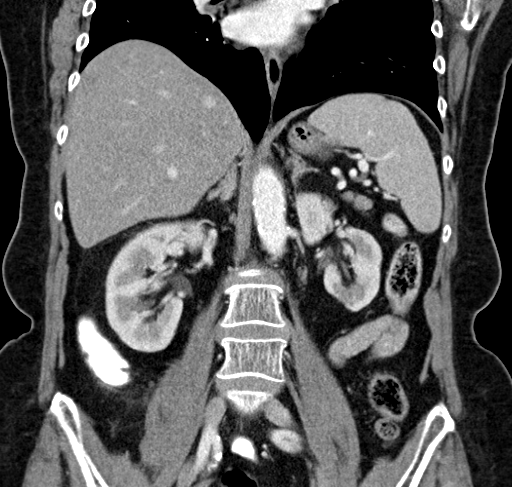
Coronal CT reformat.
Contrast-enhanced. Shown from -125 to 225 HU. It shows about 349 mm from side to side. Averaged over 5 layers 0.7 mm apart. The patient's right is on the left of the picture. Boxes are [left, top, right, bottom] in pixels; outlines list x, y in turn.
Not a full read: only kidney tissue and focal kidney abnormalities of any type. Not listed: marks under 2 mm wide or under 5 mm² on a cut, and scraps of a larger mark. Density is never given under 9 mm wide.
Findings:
Right kidney tissue: [104, 221, 205, 354]. Left kidney tissue: in two parts, outline [301, 195, 319, 196, 329, 202, 332, 207, 331, 219, 324, 233, 321, 238, 313, 245, 309, 245, 304, 240, 296, 211, 296, 201, 298, 197] and outline [349, 228, 360, 228, 368, 232, 376, 240, 382, 254, 380, 266, 380, 284, 377, 294, 368, 305, 357, 312, 350, 311, 326, 289, 326, 286, 324, 284, 324, 273, 329, 265, 336, 266, 337, 271, 342, 279, 342, 282, 346, 286, 350, 286, 355, 281, 355, 274, 351, 266, 351, 257, 354, 253, 354, 249, 348, 238, 347, 229].
No focal abnormality is marked in either kidney on this image.